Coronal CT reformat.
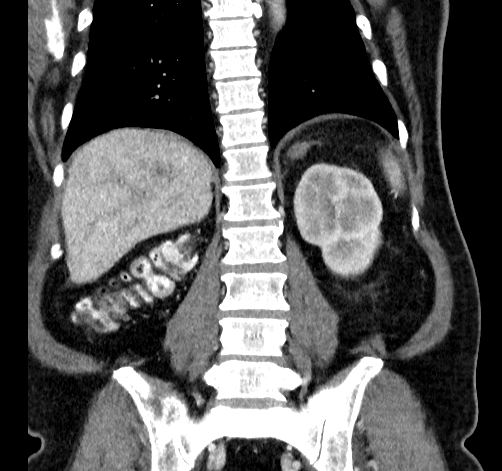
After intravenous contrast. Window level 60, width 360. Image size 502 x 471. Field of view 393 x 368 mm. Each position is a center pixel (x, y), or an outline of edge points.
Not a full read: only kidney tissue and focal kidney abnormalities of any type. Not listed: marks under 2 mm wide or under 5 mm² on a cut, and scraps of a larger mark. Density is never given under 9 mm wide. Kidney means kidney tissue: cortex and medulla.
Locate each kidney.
The right kidney is not seen on this cut. Left kidney tissue: outline (319, 164) (346, 168) (359, 173) (367, 179) (379, 200) (381, 206) (381, 221) (378, 226) (378, 231) (381, 244) (376, 249) (369, 264) (356, 273) (342, 274) (332, 270) (325, 262) (324, 255) (321, 249) (318, 246) (309, 242) (301, 235) (300, 226) (295, 217) (295, 202) (297, 190) (305, 172) (312, 166).
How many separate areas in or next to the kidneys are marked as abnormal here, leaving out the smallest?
None.
No focal abnormality is marked in the left kidney on this image.